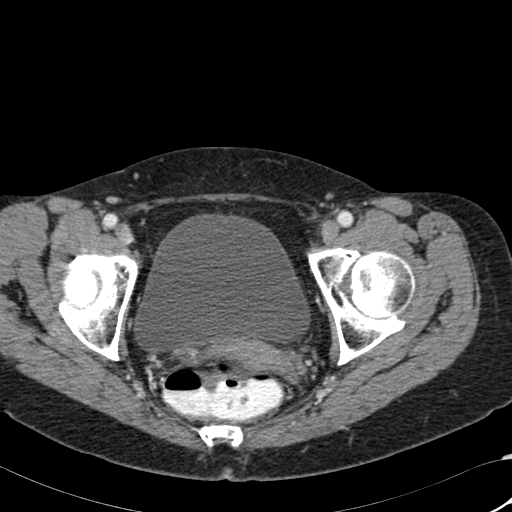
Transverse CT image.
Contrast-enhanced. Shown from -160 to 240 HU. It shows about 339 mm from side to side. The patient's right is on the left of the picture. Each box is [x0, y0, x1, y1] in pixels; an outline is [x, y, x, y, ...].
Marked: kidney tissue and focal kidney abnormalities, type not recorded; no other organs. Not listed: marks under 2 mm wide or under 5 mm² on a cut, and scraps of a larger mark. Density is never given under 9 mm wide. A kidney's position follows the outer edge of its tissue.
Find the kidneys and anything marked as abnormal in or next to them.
This slice is roughly 15 cm below the level of the kidney and shows no kidney.